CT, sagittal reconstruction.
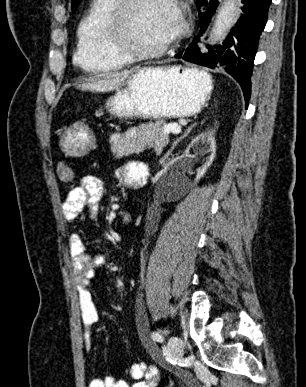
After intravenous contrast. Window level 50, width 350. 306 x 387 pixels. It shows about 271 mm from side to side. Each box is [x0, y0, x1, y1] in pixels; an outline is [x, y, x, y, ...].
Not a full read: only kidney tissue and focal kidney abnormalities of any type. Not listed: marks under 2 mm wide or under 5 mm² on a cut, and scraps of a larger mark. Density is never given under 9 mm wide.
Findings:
Left kidney tissue: outline [207, 132, 212, 132, 215, 135, 215, 141, 216, 142, 215, 149, 216, 152, 213, 164, 201, 178, 197, 178, 195, 176, 196, 169, 207, 158, 210, 149, 208, 147, 209, 142, 204, 140, 196, 141, 191, 147, 189, 154, 185, 154, 185, 150, 194, 138, 202, 133].
The left kidney shows no marked focal lesion here.